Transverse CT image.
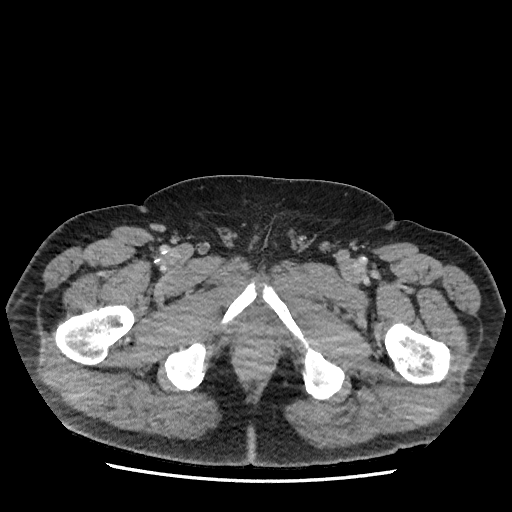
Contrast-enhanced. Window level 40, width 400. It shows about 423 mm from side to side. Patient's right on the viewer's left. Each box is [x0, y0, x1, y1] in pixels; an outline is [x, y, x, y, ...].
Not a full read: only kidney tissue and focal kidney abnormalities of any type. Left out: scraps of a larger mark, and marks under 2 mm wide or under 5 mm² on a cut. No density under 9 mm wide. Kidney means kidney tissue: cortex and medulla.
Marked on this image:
This slice is roughly 18 cm below the level of the kidneys and shows no kidney.